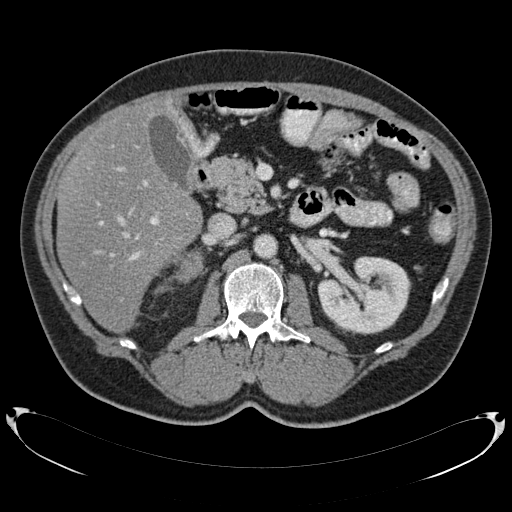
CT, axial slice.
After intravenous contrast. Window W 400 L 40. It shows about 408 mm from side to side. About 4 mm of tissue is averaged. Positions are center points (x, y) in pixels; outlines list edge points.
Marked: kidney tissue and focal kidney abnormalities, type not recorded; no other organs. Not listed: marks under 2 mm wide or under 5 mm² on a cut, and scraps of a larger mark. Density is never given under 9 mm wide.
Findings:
The right kidney ends at about this level. Left kidney tissue: outline (361, 257) (375, 257) (392, 262) (404, 271) (409, 283) (406, 303) (396, 319) (384, 329) (369, 334) (349, 330) (332, 319) (325, 312) (321, 304) (320, 296) (318, 294) (318, 287) (321, 284) (321, 281) (334, 280) (335, 282) (341, 285) (341, 294) (345, 298) (352, 301) (358, 306) (362, 306) (364, 304) (364, 292) (369, 287) (376, 286) (378, 283) (374, 277) (364, 280) (358, 277) (356, 272) (356, 265) (357, 261).
No abnormality is recorded in the left kidney on this cut.